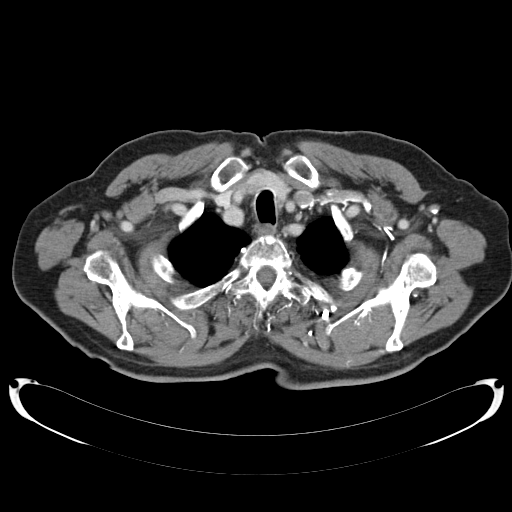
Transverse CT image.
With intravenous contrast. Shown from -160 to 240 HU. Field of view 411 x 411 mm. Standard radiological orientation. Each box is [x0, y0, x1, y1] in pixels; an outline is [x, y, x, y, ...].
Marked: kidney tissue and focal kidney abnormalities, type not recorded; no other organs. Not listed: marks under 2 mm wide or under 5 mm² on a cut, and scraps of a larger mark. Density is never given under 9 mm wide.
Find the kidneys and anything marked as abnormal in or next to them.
The slice lies above the level of the kidneys, by roughly 25 cm; no kidney tissue is cut.